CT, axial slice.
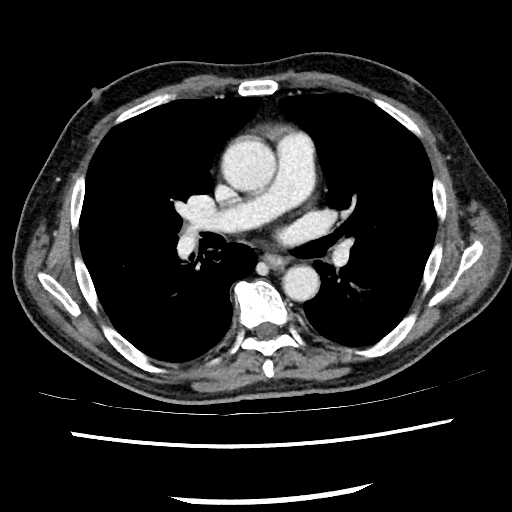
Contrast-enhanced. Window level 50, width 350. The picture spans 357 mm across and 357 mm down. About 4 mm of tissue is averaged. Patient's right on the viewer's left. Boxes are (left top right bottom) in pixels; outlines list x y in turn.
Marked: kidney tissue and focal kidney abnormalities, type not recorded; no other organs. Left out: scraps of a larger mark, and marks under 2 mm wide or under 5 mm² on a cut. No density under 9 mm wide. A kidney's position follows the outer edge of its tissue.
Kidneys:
No kidney is on this slice, which lies about 13 cm above the level of the kidneys.